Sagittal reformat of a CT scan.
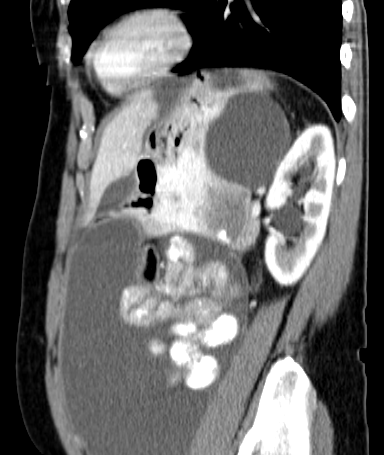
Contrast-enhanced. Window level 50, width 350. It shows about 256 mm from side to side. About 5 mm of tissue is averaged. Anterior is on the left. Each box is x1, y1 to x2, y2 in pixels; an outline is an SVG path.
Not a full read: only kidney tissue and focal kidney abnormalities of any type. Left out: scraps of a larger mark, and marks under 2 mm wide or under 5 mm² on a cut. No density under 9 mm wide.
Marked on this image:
Left kidney tissue: x1=263 y1=122 x2=337 y2=287.
The left kidney shows no marked focal lesion here.